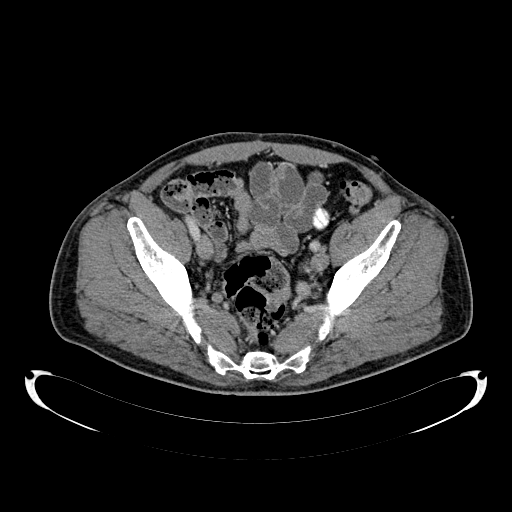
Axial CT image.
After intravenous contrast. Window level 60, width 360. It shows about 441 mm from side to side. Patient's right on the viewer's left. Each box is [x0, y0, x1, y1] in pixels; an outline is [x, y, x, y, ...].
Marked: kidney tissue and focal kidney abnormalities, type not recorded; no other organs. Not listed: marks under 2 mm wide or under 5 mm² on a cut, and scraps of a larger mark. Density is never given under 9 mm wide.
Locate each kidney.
No kidney is on this slice, which lies about 10 cm below the level of the kidneys.
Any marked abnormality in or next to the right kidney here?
No.
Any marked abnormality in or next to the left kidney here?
No.